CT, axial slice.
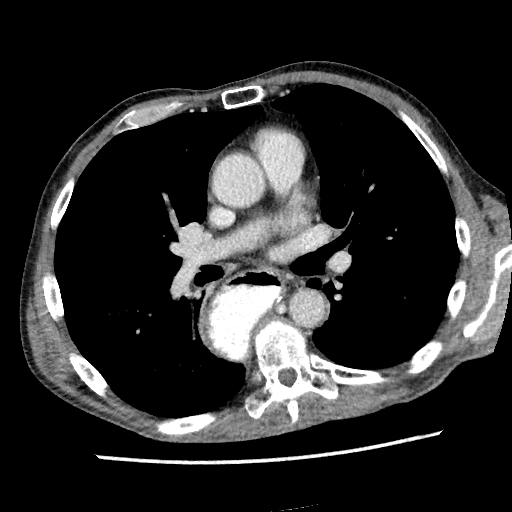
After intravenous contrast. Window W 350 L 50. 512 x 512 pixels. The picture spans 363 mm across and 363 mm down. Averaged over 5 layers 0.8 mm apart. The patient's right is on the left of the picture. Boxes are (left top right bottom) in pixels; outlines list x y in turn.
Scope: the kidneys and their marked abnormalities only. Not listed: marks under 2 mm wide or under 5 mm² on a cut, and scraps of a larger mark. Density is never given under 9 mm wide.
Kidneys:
This slice is about 9 cm above the level of the kidneys and shows no kidney.